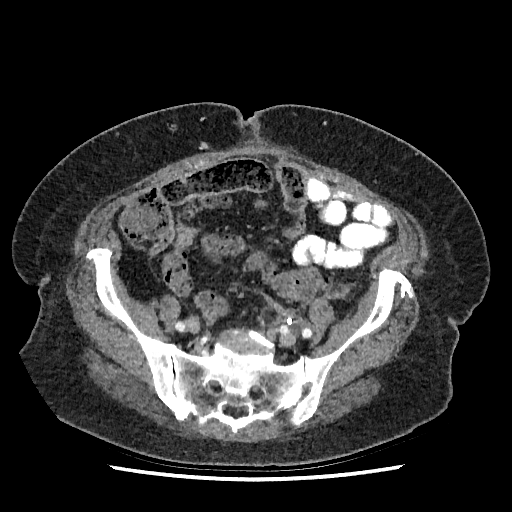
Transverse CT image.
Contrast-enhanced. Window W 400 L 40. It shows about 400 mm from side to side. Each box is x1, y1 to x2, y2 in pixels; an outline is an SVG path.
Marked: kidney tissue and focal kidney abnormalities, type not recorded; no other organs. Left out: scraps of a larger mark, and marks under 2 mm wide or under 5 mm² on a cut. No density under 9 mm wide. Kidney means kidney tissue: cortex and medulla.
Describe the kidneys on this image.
No kidney is on this slice, which lies roughly 6 cm below the level of the kidneys.